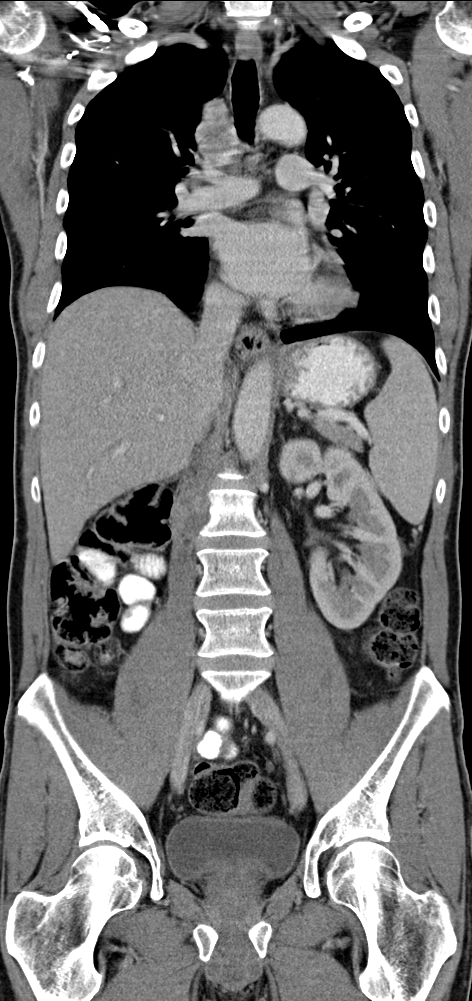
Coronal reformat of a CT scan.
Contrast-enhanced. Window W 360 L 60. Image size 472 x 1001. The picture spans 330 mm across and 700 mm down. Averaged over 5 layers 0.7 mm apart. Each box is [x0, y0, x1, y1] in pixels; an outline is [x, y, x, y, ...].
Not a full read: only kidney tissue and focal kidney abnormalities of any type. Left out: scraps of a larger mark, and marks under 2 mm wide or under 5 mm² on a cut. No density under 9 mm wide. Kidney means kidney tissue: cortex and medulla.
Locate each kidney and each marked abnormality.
There is no right kidney. Left kidney tissue: [277, 437, 404, 634].
No focal abnormality is marked in the left kidney on this image.